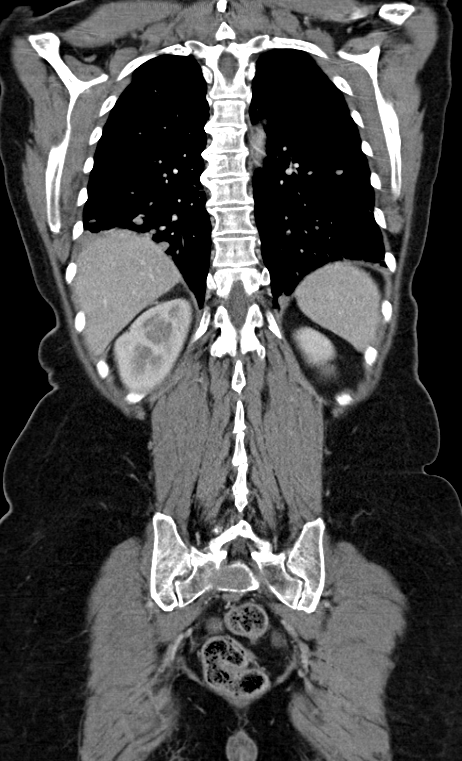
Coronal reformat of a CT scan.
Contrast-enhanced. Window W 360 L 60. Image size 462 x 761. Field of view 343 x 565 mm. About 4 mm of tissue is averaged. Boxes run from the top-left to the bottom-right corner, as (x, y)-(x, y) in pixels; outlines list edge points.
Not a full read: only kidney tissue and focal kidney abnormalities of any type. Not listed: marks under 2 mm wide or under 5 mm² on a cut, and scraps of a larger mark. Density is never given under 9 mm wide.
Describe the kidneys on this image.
Right kidney tissue: outline (174, 298) (181, 298) (187, 301) (191, 307) (192, 313) (189, 324) (186, 328) (186, 329) (188, 330) (186, 340) (169, 375) (159, 385) (146, 392) (134, 391) (126, 388) (114, 354) (117, 341) (124, 333) (130, 330) (132, 324) (151, 306) (158, 302) (167, 301). Left kidney tissue: outline (303, 327) (311, 328) (323, 334) (331, 342) (335, 350) (335, 358) (330, 363) (330, 366) (333, 368) (331, 372) (326, 373) (321, 368) (310, 364) (298, 347) (294, 336).
Focal lesion of the right kidney, at (125, 328)-(131, 333); seen only at its margin on this cut.
No focal abnormality is marked in the left kidney on this image.